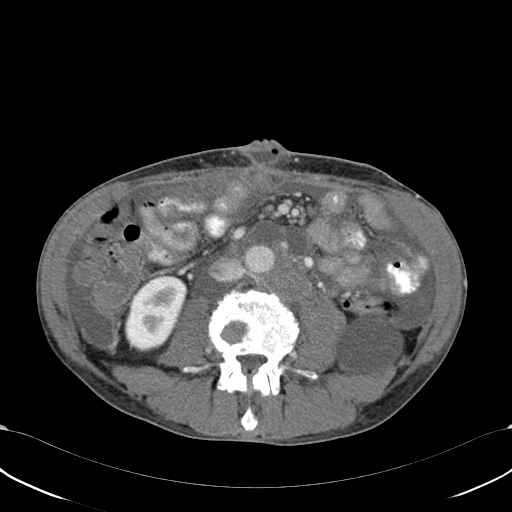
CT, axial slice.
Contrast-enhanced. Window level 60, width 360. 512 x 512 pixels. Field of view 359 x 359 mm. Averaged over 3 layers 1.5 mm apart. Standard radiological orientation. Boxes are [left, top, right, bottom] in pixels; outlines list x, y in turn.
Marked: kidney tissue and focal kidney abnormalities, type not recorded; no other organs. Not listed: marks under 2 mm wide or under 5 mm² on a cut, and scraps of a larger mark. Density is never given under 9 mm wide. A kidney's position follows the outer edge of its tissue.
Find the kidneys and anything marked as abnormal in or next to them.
Right kidney tissue: [125, 275, 189, 351], cut through its lower pole. No left kidney on this image.
No lesion is recorded in the right kidney on this cut.